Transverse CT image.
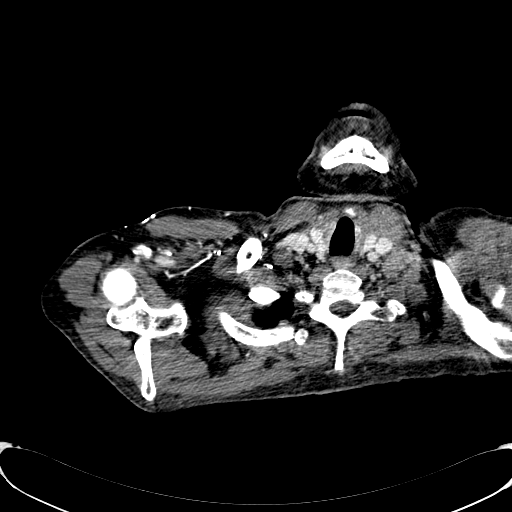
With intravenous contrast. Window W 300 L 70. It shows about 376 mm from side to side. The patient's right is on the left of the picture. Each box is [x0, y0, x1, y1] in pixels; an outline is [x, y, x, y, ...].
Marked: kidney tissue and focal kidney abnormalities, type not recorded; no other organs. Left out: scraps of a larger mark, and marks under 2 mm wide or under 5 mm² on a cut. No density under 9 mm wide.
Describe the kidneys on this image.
No kidney is on this slice, which lies roughly 26 cm above the level of the kidneys.